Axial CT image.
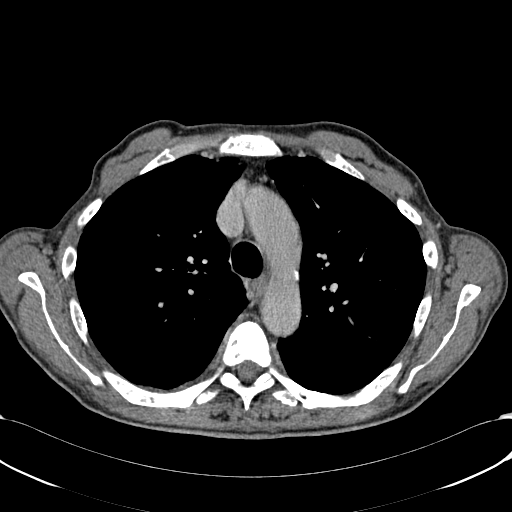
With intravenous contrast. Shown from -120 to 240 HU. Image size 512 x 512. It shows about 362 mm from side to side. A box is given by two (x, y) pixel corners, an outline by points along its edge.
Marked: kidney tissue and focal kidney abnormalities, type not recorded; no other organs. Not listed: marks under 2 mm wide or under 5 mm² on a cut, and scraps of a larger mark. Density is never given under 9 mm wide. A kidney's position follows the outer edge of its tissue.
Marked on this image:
This slice is about 20 cm above the level of the kidneys and shows no kidney.